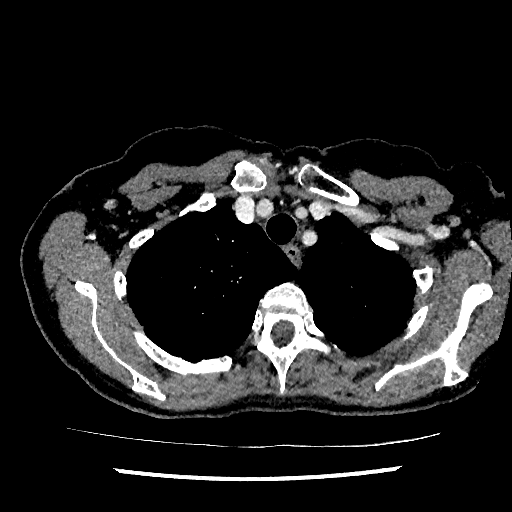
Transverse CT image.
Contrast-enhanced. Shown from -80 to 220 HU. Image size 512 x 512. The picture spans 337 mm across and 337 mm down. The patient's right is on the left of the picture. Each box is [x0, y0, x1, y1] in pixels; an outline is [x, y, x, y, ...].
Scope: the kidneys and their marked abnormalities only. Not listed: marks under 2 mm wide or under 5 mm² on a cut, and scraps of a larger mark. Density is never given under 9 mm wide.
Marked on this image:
This slice is about 24 cm above the level of the kidneys and shows no kidney.